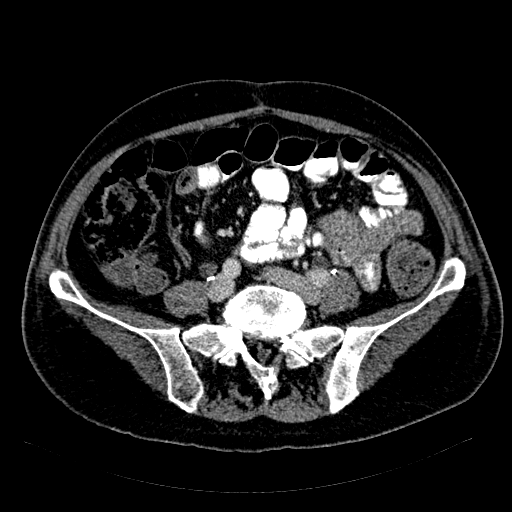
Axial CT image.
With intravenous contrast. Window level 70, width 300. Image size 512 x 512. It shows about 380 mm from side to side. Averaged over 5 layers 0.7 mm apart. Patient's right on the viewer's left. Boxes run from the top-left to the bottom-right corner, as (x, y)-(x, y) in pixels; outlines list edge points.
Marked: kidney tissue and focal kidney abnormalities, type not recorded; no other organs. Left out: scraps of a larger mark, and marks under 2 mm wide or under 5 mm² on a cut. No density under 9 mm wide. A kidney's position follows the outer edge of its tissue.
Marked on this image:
This slice is about 4 cm below the level of the kidneys and shows no kidney.